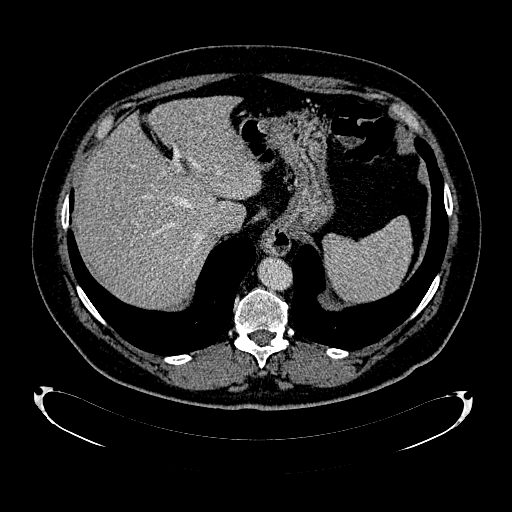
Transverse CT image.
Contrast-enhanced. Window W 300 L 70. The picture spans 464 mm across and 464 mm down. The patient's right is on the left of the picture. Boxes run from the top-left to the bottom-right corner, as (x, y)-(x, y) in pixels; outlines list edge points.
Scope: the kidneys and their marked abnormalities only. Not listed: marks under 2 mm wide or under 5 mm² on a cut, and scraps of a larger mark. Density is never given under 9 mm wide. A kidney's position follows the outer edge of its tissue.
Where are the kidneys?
No kidney is on this slice, which lies roughly 4 cm above the level of the kidneys.
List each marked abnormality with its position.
None.